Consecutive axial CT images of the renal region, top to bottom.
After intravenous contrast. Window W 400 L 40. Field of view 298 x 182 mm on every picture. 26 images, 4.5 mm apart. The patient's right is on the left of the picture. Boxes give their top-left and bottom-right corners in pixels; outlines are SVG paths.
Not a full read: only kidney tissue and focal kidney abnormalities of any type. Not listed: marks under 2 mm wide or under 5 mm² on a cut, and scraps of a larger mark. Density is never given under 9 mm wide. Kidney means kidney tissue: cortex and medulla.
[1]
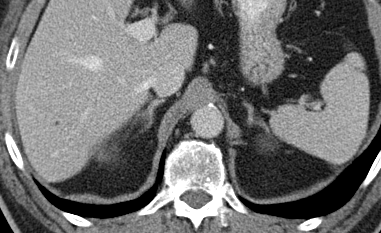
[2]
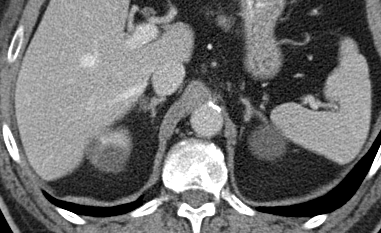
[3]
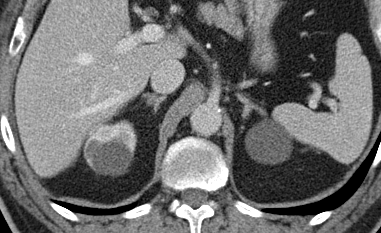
The right kidney comes into view on image 2. The right kidney shows a lesion that goes on past image 3. A lesion on the left continues beyond image 3.
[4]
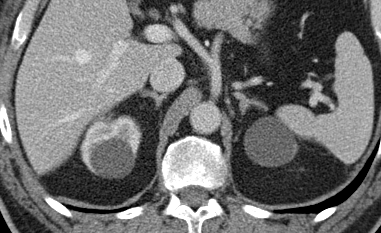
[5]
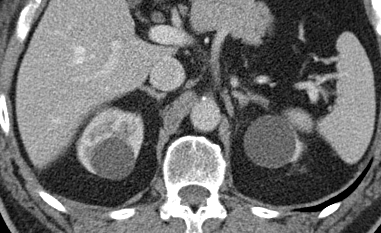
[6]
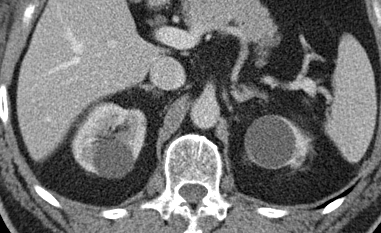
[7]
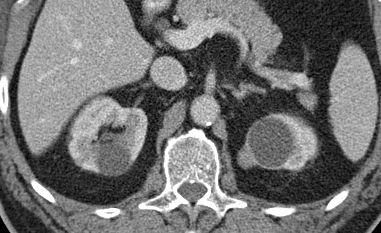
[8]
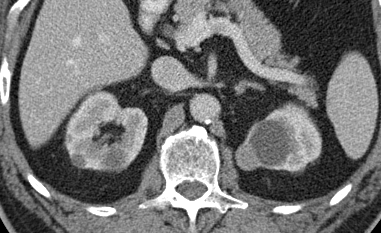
Left kidney: first seen on image 5. On image 5, right kidney outline M112 109L139 115L142 122L141 146L137 156L134 157L132 146L124 140L115 136L109 138L96 145L90 156V164L96 174L95 175L86 168L79 159L78 141L85 127L95 115L104 110Z and left kidney x1=289 y1=130 x2=305 y2=164. Lesion of the right kidney, medial upper third, 6 by 5 mm, on image 6 at x1=141 y1=121 x2=147 y2=126. 6 by 5 mm lesion of the right kidney, lateral middle third, seen from image 7 to 8; on image 8 it is at x1=65 y1=133 x2=74 y2=143. Another lesion on the right continues beyond image 8. The left kidney shows a lesion that goes on past image 8.
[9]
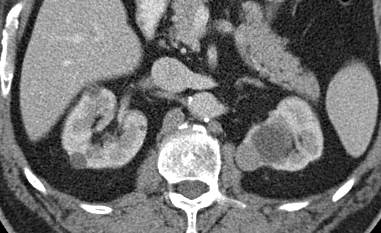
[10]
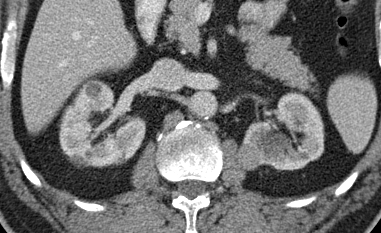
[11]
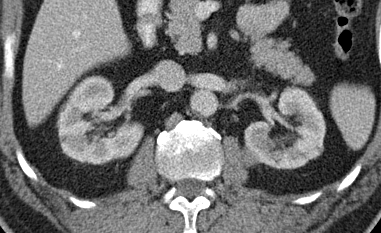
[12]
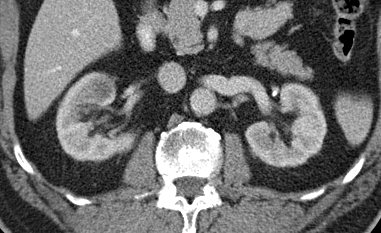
On image 10, right kidney outline M102 84L110 88L114 97L113 102L108 109L95 112L90 117L89 121L91 124V130L88 137L91 143L94 145L105 139L114 137L123 126L133 118H139L142 120L145 125V135L141 145L130 158L125 159L126 154L124 152L118 159V163L104 166L86 165V161L81 155H74L69 159L65 153L60 141L61 121L67 108L69 106H75L77 104L75 100L76 96L85 86L86 93L90 97L96 98L102 91Z and left kidney outline M289 93H296L304 96L314 106L321 119L324 129V152L318 158L313 160L304 167L294 170H282L268 165L260 164L261 158L259 152L250 144L244 143V140L248 129L253 124L269 121L275 130L273 129V133L266 135L261 141V145L266 159H269L278 151L284 148L286 145L295 148L299 144L302 137V134L293 128L283 125L277 120V109L279 103L282 98Z. The right kidney has a lesion of 6 by 5 mm, medial upper third, on image 9 at x1=139 y1=124 x2=148 y2=132. 36 by 34 mm lesion of the right kidney, posterior upper third, seen from image 1 to 9; on image 5 it is at outline M114 136L125 140L132 145L135 157V166L132 172L127 177L120 180L109 179L96 174L90 165V155L95 145Z; about 5 HU inside, near water density. 11 by 5 mm lesion of the right kidney, anterolateral middle third, seen on image 10, x1=70 y1=99 x2=78 y2=107. The right kidney has a lesion of 15 by 14 mm, posterolateral middle third, on images 8 to 10, widest on image 9 at x1=68 y1=151 x2=88 y2=170; mean about 15 HU, near water density. 8 by 4 mm lesion of the right kidney, posteromedial part, at the junction of the middle third and upper third, on image 10 at x1=117 y1=151 x2=127 y2=163. Lesion of the right kidney, anterolateral part, at the junction of the lower third and middle third, 8 by 5 mm, seen on image 11, x1=58 y1=101 x2=68 y2=113. Lesion of the right kidney, lateral middle third, 8 by 5 mm, on image 11 at x1=59 y1=133 x2=69 y2=144. The left kidney has a lesion of 6 by 5 mm, posterolateral upper third, on image 11 at x1=316 y1=145 x2=325 y2=154. 49 by 40 mm lesion of the left kidney, upper third, on images 1 to 11, widest on image 7 at outline M268 117H277L283 120L291 128L294 134L295 144L289 161L285 165L277 168H266L259 164L251 168H242L238 163L237 153L247 145L249 132L254 123L263 118Z; attenuation near 10 HU, hypodense to the adjacent parenchyma (105 HU). 14 by 13 mm lesion of the right kidney, anterior middle third, seen from image 8 to 11; on image 9 it is at x1=84 y1=81 x2=103 y2=101; about 20 HU inside, darker than the nearby kidney tissue (about 95 HU). A further lesion on the right goes on past image 12.
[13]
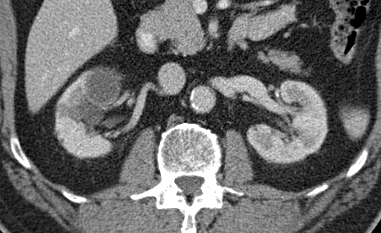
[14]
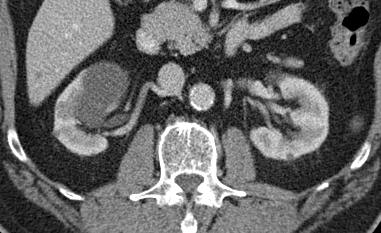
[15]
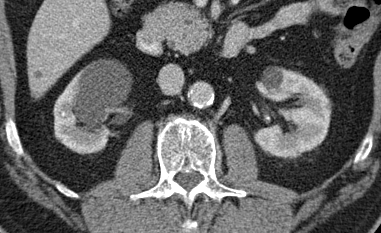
Image 13: right kidney outline M85 72V74L89 72L86 80L88 93L100 105L88 100H85L82 106L81 117L84 118V121L79 119L77 121V123L83 126L88 134L101 135L102 137L109 140L113 145L112 150L108 154L94 159L88 157L84 159L71 154L63 145L64 139L59 138V134V133L57 135L56 131V112L60 98L69 86Z and left kidney x1=245 y1=78 x2=330 y2=166. Lesion of the right kidney, posterolateral part, at the junction of the lower third and middle third, 5 by 5 mm, on image 13 at x1=57 y1=137 x2=65 y2=145. Left renal lesion, on image 13 at x1=252 y1=127 x2=259 y2=132; smaller than 5 mm in this plane. Lesion of the right kidney, lateral part, at the junction of the lower third and middle third, 6 by 6 mm, seen on image 14, x1=51 y1=129 x2=61 y2=138. Lesion of the right kidney, on image 14 at x1=89 y1=152 x2=96 y2=158; under 5 mm on this cut. 5 by 4 mm lesion of the left kidney, posterior part, at the junction of the middle third and upper third, seen on image 15, x1=295 y1=149 x2=302 y2=157. 6 by 5 mm lesion of the left kidney, posterior upper third, seen from image 14 to 15; on image 14 it is at x1=285 y1=152 x2=294 y2=161. A further lesion on the right goes on past image 15. Another lesion on the left continues beyond image 15.
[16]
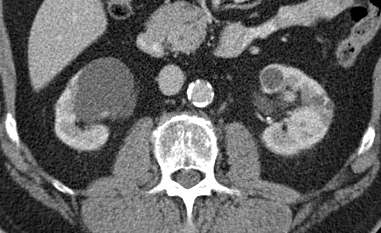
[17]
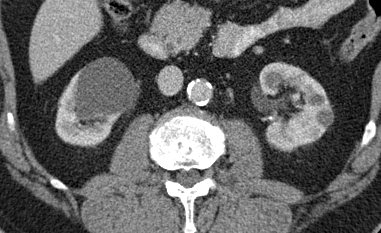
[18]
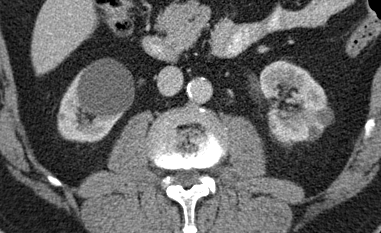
Image 18: right kidney outline M80 72L82 74L80 76L77 87L76 97L81 106L86 111H80L77 113V117L83 125L87 121L93 120L92 113L99 115H109L122 112L121 116L114 122L102 139L91 144L81 143L68 138L64 136L59 129V120H63L66 116L65 114L59 113L62 99L73 80Z and left kidney outline M277 61L293 64L306 71L316 81L326 96L327 107L320 108L316 113L317 121L322 125H325V128L322 129L314 124L311 125L308 129V140L306 141L286 144L277 140L271 132V129H275L277 127L274 124L271 125L270 123V114L274 110H277L283 115H287L296 111L301 104L300 98L296 95L294 88L290 84H281L278 90L275 92L274 96L272 97L266 96L262 91L260 85V74L267 66Z. 6 by 5 mm lesion of the right kidney, anterior lower third, seen on image 16, x1=66 y1=81 x2=75 y2=91. 7 by 5 mm lesion of the right kidney, anterolateral lower third, on image 17 at x1=56 y1=102 x2=63 y2=109. Lesion of the left kidney, anteromedial part, at the junction of the lower third and middle third, 20 by 17 mm, on images 14 to 17, widest on image 16 at x1=260 y1=66 x2=284 y2=91; mean about 5 HU, close to water in density. The left kidney has a lesion of 6 by 5 mm, middle third, on images 16 to 17, widest on image 16 at x1=299 y1=120 x2=308 y2=128. 6 by 6 mm lesion of the right kidney, lateral lower third, on image 18 at x1=57 y1=112 x2=67 y2=121. Left renal lesion, seen on image 18, x1=270 y1=123 x2=278 y2=130; under 5 mm on this cut. Another lesion on the right continues beyond image 18. A further lesion on the left goes on past image 18.
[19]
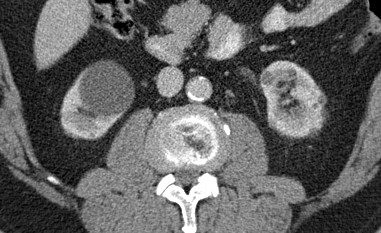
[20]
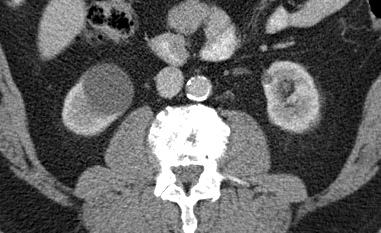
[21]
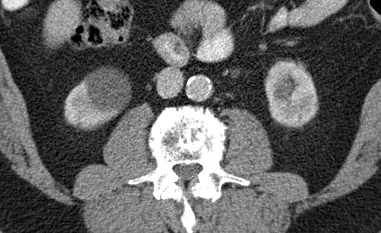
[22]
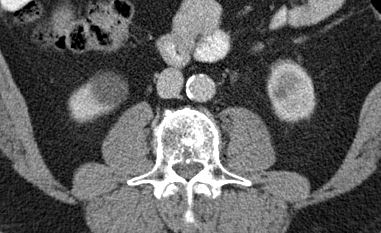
On image 22, right kidney outline M88 83L91 87V91L93 95L103 104H109L111 108L99 113L96 116L88 120H81L77 118L73 113L72 99L79 90Z and left kidney x1=266 y1=59 x2=318 y2=125. Lesion of the left kidney, lateral part, at the junction of the lower third and middle third, 5 by 5 mm, on image 19 at x1=312 y1=102 x2=319 y2=110. Lesion of the left kidney, anterior lower third, 5 by 5 mm, on images 18 to 19, widest on image 18 at x1=286 y1=69 x2=295 y2=77. 17 by 15 mm lesion of the left kidney, lateral middle third, seen from image 15 to 19; on image 17 it is at x1=314 y1=106 x2=335 y2=130; about 25 HU inside, hypodense to the adjacent parenchyma (115 HU). 11 by 11 mm lesion of the left kidney, anteromedial lower third, seen from image 19 to 20; on image 19 it is at x1=260 y1=70 x2=276 y2=86; mean about 35 HU, hypodense to the adjacent parenchyma (85 HU). Lesion of the left kidney, lateral part, at the junction of the lower third and middle third, 7 by 7 mm, seen from image 19 to 20; on image 19 it is at x1=318 y1=95 x2=328 y2=105. 10 by 9 mm lesion of the left kidney, medial lower third, on images 21 to 22, widest on image 22 at x1=272 y1=86 x2=287 y2=100; about 25 HU inside, darker than the nearby kidney tissue (about 90 HU). A lesion on the right continues beyond image 22.
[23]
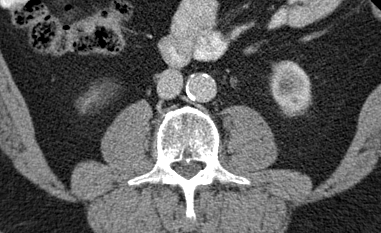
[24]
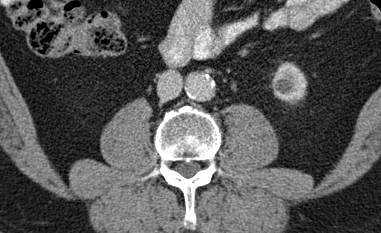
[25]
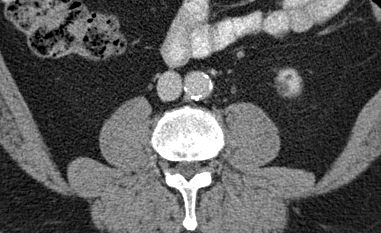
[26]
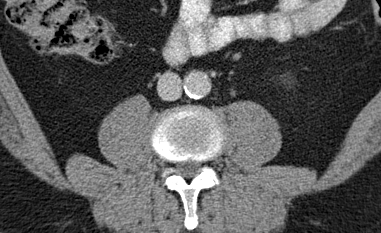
On image 25, left kidney outline M283 69L296 70L298 74L300 75L301 78V92L297 94L296 96H286L290 91V84L288 81L292 79L293 76L290 74L287 75L285 78L286 81H282L278 79L279 71Z. Lesion of the right kidney, anteromedial lower third, 56 by 44 mm, on images 12 to 23, widest on image 16 at outline M107 57L121 60L127 66L129 71L133 74V92L126 105L122 109L115 112H106L103 114V117L99 122L88 123L78 118L74 114L73 110L75 94L77 90L78 76L83 68L88 65L91 61Z; about 10 HU inside, near water density, hypodense to the adjacent parenchyma (100 HU). The left kidney has a lesion of 15 by 14 mm, lower third, seen from image 23 to 25; on image 24 it is at x1=274 y1=78 x2=295 y2=97; attenuation near 15 HU, near water density. The right kidney ends on image 23. Left kidney: last seen on image 25.
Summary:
The right kidney measures about 10.5 cm from pole to pole (tissue volume about 120 mL), with 17 marked lesions.
The left kidney measures about 11.5 cm from pole to pole (tissue volume about 140 mL), with 15 marked lesions seen on these images.